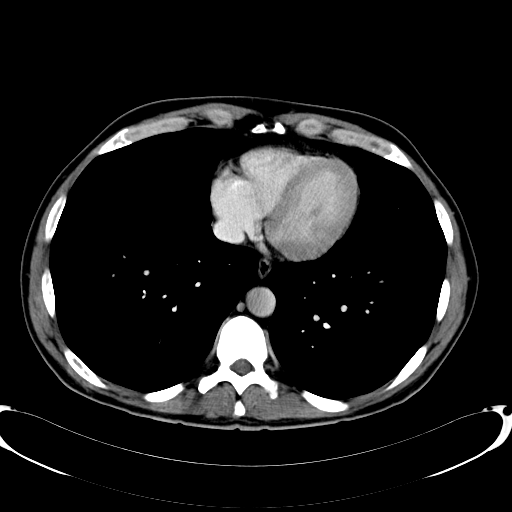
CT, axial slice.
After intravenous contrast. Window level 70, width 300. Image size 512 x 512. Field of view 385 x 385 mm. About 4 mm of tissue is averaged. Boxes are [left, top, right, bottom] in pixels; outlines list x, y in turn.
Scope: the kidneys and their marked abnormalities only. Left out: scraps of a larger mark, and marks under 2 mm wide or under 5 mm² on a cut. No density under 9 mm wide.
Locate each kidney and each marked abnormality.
This slice is about 9 cm above the level of the kidneys and shows no kidney.